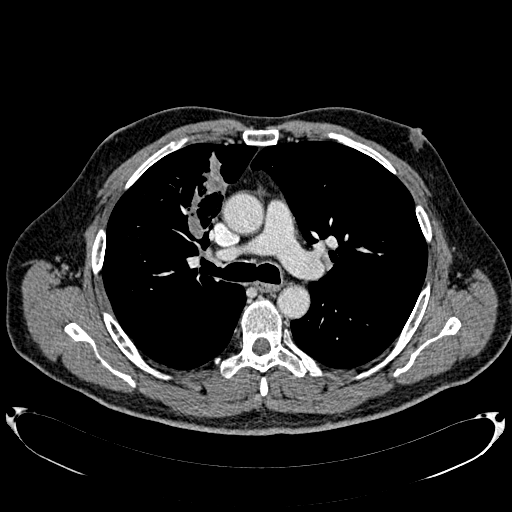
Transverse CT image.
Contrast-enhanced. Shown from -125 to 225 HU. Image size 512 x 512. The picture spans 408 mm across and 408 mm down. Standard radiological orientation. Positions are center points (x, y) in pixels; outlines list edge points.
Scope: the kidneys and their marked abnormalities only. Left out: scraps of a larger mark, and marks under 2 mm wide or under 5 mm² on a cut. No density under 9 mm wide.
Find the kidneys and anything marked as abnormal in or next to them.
No kidney is on this slice, which lies about 20 cm above the level of the kidneys.